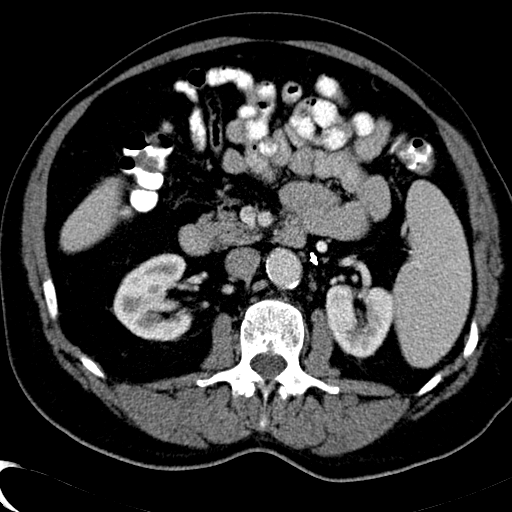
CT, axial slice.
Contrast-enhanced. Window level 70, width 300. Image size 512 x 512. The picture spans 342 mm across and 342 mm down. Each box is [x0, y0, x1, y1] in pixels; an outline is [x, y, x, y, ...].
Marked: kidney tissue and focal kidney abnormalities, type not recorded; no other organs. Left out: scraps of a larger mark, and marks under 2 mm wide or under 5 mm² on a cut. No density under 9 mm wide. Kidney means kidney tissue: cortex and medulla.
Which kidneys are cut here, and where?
Right kidney [111, 253, 194, 343], at the level of its mid portion. Left kidney tissue: [324, 284, 396, 360].
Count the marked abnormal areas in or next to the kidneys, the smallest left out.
None.
No focal abnormality is marked in either kidney on this image.